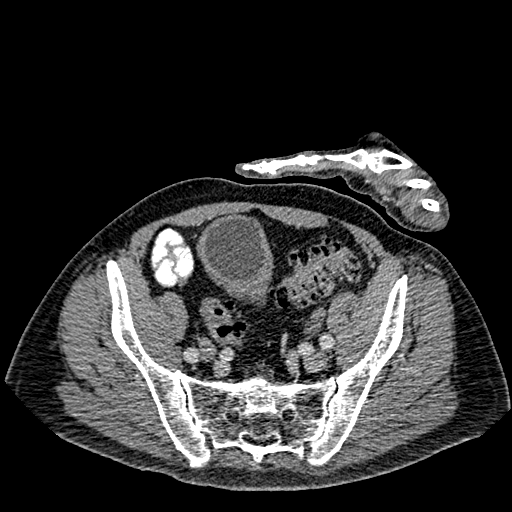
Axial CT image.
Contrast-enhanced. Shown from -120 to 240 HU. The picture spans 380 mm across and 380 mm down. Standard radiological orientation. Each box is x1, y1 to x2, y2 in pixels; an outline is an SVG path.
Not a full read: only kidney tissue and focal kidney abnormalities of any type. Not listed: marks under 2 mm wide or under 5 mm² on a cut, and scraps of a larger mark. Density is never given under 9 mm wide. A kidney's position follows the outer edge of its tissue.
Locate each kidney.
The slice lies below the level of the kidney, by about 9 cm; no kidney tissue is cut.
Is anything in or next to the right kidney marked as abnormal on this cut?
No.
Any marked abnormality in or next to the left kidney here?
No.